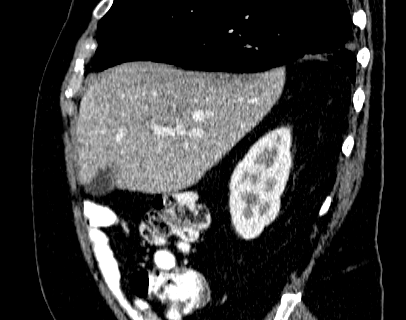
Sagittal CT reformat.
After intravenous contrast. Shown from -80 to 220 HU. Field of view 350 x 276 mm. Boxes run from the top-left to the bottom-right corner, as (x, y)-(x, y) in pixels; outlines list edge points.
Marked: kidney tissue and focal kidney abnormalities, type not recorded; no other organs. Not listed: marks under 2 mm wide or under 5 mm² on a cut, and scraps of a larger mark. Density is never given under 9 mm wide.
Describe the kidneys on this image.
Right kidney (228, 127)-(293, 242).
No focal abnormality is marked in the right kidney on this image.